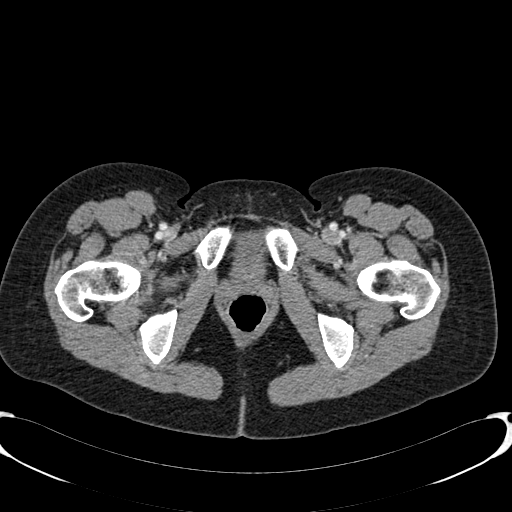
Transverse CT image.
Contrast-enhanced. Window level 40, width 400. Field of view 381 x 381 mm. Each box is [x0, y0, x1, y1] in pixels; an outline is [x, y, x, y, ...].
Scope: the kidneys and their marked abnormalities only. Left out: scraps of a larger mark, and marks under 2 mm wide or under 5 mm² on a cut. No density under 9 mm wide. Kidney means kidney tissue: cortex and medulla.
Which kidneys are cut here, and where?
The slice lies below the level of the kidneys, by about 21 cm; no kidney tissue is cut.
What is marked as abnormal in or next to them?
None.